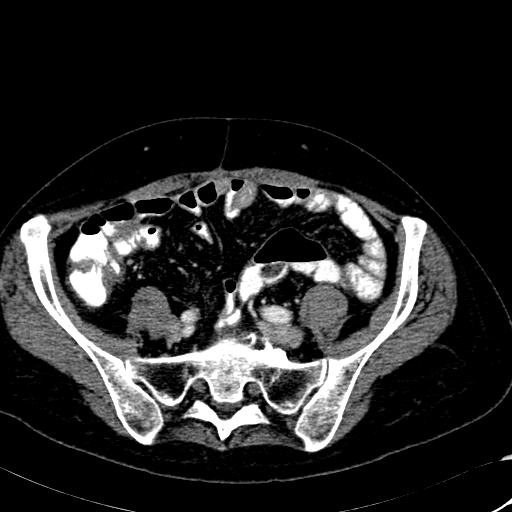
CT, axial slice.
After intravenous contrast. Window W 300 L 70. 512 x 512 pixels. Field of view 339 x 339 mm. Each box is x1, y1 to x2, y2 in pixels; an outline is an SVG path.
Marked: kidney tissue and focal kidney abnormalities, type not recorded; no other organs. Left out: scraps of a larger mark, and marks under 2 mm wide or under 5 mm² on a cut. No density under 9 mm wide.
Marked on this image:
No kidney is on this slice, which lies about 8 cm below the level of the kidney.